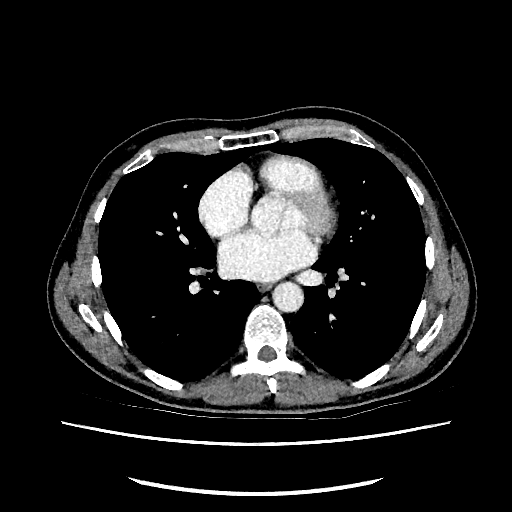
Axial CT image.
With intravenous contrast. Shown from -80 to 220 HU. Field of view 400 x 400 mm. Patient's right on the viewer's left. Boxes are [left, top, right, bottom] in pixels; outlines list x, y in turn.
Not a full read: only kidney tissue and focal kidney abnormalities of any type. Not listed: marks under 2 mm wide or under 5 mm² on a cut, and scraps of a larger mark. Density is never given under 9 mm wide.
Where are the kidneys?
No kidney is on this slice, which lies about 13 cm above the level of the kidneys.
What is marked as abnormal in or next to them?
None.